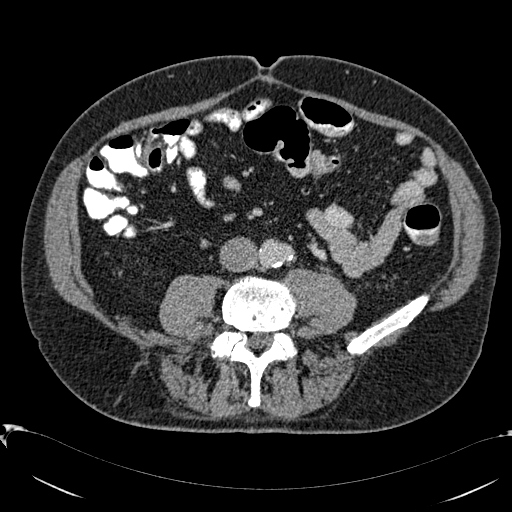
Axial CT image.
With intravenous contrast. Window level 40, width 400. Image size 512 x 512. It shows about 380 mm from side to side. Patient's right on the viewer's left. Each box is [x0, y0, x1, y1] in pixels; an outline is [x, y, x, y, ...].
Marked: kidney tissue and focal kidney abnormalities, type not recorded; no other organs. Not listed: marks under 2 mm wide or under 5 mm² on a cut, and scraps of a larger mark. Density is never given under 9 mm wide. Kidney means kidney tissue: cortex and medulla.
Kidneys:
No kidney is on this slice, which lies about 3 cm below the level of the kidney.